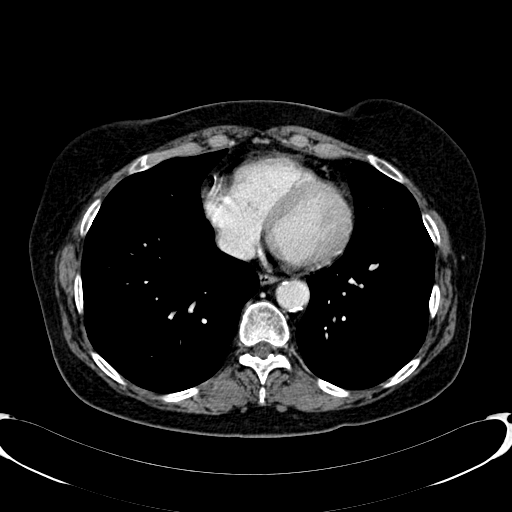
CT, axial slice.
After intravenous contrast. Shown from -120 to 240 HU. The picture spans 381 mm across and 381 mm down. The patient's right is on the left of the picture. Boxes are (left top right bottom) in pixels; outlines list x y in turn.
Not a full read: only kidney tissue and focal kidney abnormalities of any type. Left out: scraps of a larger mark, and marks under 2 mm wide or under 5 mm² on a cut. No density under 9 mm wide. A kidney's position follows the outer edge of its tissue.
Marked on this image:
This slice is about 7 cm above the level of the kidney and shows no kidney.